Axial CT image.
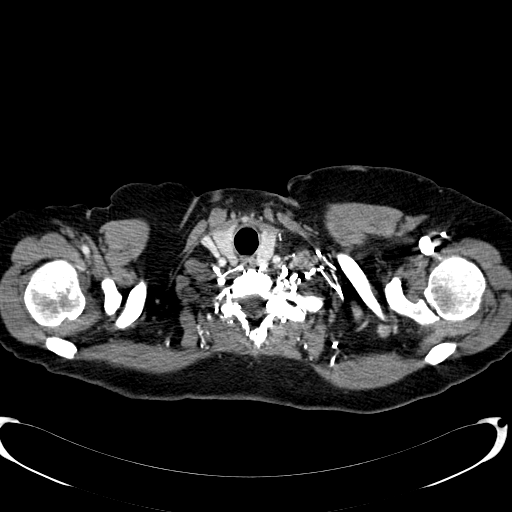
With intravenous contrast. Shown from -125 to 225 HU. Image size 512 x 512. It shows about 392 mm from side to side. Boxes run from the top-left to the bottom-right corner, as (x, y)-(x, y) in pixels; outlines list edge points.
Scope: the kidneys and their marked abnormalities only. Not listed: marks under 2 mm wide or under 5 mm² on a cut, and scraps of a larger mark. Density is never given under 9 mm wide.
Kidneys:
This slice is about 29 cm above the level of the kidneys and shows no kidney.